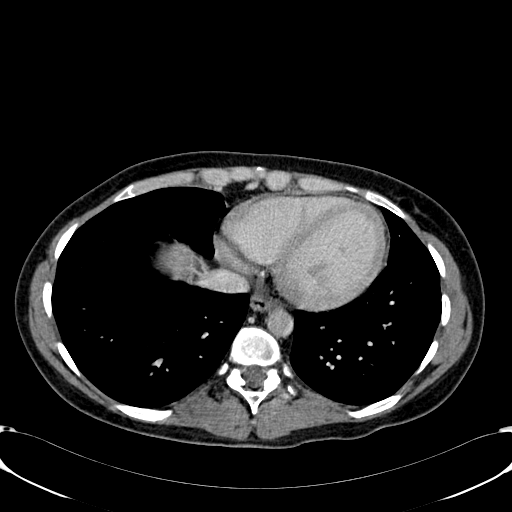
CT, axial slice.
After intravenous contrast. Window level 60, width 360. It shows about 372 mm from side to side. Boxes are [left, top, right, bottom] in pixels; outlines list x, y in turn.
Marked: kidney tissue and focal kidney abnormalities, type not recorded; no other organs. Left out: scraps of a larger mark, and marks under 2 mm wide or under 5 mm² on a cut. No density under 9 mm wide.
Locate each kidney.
The slice lies above the level of the kidneys, by about 4 cm; no kidney tissue is cut.
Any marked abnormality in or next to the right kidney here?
No.
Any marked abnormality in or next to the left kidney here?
No.